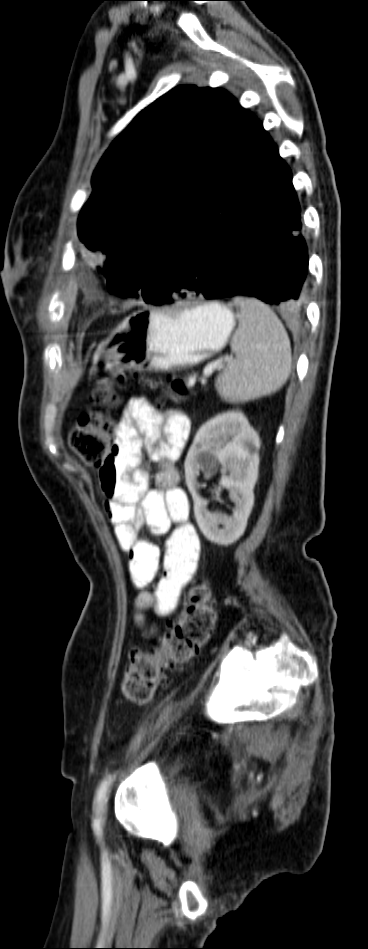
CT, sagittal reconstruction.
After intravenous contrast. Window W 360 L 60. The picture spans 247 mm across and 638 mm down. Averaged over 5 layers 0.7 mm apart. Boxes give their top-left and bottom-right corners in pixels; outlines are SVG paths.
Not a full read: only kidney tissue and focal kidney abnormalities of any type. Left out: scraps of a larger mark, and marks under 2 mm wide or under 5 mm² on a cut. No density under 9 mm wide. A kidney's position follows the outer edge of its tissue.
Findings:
The left renal parenchyma is at x1=183 y1=410 x2=263 y2=549.
- Focal abnormality of the left kidney, at x1=195 y1=442 x2=202 y2=449; smaller than 5 mm in this plane.
- The left kidney has a focal abnormality of 17 mm, anterior middle third, at x1=196 y1=450 x2=221 y2=474; average density 30 HU, lower than the kidney tissue beside it (about 100 HU).
- Focal abnormality of the left kidney, posterior part, 10 mm, at x1=244 y1=441 x2=258 y2=455.